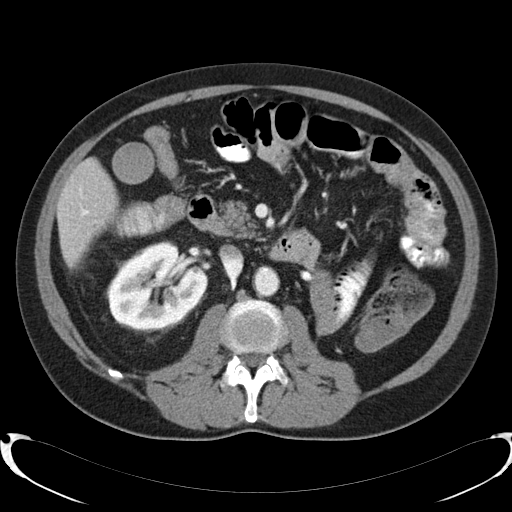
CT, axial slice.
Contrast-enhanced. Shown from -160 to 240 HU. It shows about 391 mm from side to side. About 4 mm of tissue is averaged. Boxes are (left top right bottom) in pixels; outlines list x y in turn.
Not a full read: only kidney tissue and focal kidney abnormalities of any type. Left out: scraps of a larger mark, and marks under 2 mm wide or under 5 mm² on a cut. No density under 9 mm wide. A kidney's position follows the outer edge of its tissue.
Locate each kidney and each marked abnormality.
Right kidney (107 242 210 332), cut through its middle third. The left kidney is absent.
| Finding and side | Description | Size on this cut | Attenuation | Position |
|---|---|---|---|---|
| focal lesion, right kidney | anteromedial part | 6 x 5 mm | - | (192 265 200 274) |